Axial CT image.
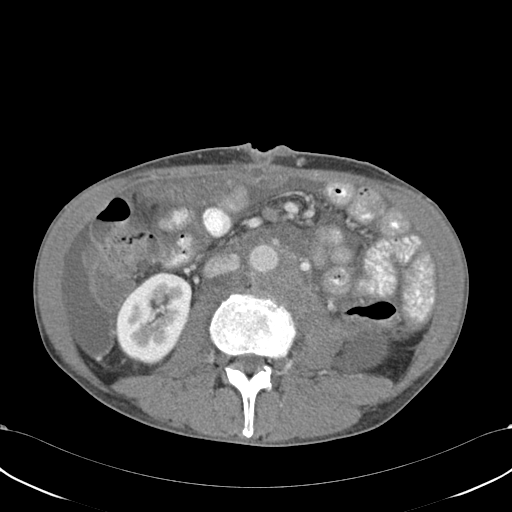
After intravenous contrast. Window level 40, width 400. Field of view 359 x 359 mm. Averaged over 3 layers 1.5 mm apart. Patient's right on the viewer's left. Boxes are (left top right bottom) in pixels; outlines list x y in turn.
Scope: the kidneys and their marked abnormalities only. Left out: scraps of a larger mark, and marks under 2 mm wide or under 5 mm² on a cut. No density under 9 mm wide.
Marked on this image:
Right kidney (115 271 193 366), cut through its lower pole. The left kidney is absent.
The right kidney shows no marked focal lesion here.